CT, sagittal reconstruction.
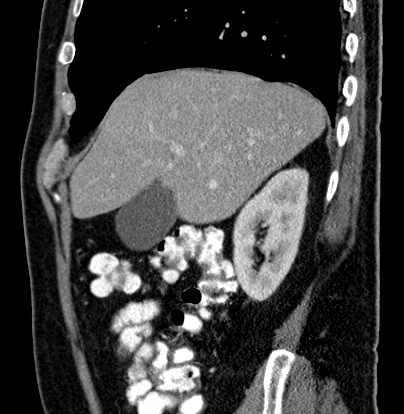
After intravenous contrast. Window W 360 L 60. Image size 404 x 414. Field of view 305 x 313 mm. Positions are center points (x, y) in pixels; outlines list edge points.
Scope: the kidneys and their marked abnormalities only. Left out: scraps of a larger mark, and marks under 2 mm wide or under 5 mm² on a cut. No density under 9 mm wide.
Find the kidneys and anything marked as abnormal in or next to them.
Right kidney tissue: outline (287, 169) (304, 169) (309, 176) (308, 199) (305, 212) (305, 224) (300, 236) (297, 255) (289, 272) (271, 295) (268, 298) (259, 301) (250, 297) (244, 292) (237, 277) (238, 274) (233, 261) (233, 229) (236, 224) (236, 220) (245, 204) (260, 192) (272, 177).
The right kidney shows no marked lesion here.